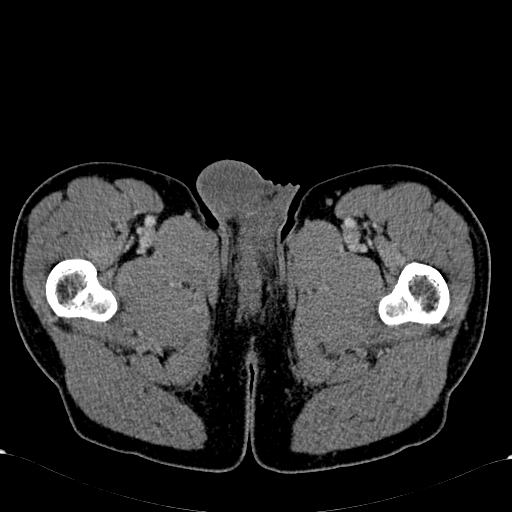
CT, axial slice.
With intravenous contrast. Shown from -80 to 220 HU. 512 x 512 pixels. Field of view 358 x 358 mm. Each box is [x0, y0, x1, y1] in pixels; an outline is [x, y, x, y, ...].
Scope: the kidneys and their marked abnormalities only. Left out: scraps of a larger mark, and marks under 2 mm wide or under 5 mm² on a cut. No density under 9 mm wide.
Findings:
This slice is roughly 25 cm below the level of the kidney and shows no kidney.